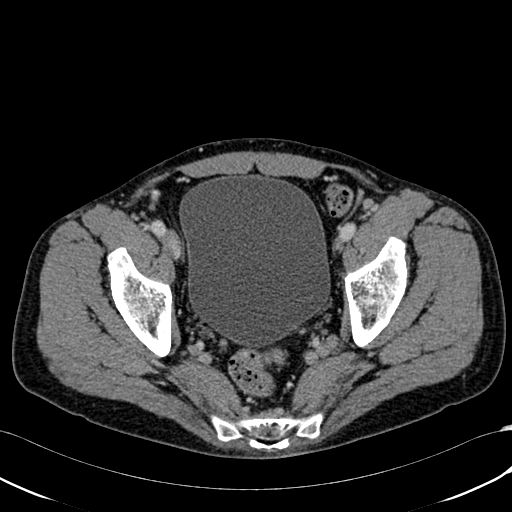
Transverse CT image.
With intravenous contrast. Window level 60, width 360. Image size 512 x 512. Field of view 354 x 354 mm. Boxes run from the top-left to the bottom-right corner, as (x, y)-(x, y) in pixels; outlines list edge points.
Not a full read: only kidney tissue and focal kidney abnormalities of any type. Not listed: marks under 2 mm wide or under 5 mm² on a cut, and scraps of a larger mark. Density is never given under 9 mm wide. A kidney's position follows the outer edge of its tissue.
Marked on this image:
No kidney is on this slice, which lies about 13 cm below the level of the kidneys.